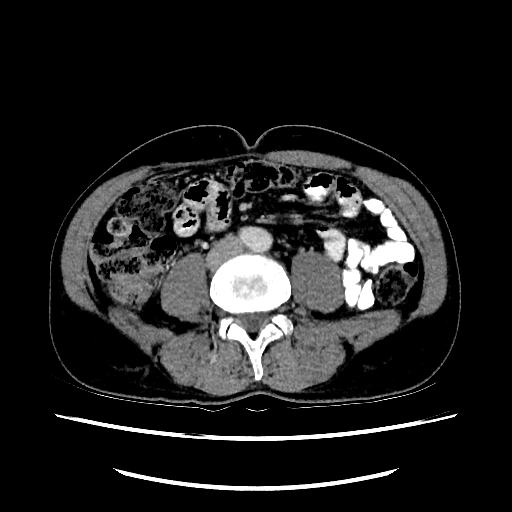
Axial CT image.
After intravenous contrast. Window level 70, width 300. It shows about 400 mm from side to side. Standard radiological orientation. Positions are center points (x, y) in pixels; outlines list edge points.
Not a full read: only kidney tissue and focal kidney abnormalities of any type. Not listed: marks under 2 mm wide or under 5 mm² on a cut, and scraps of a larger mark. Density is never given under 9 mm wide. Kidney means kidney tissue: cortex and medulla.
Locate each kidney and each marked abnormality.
This slice is roughly 3 cm below the level of the kidneys and shows no kidney.